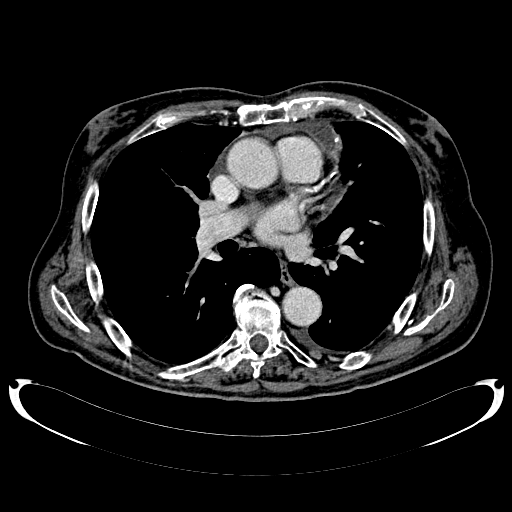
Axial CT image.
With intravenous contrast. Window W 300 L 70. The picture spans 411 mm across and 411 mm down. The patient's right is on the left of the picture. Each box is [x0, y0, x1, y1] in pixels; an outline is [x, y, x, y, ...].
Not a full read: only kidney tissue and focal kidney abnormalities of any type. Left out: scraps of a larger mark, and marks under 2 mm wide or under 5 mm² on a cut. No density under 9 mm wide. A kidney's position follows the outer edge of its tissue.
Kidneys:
This slice is roughly 14 cm above the level of the kidneys and shows no kidney.